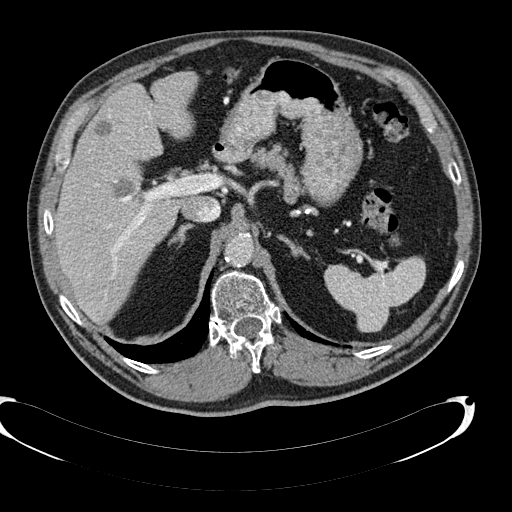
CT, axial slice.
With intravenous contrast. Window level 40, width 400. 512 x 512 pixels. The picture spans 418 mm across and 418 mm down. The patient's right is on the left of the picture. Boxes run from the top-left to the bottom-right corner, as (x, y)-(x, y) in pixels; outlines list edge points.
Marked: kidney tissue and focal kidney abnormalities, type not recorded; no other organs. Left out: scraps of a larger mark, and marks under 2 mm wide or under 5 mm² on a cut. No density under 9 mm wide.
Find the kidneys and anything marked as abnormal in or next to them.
This slice is less than 3 cm above the level of the kidneys and shows no kidney.